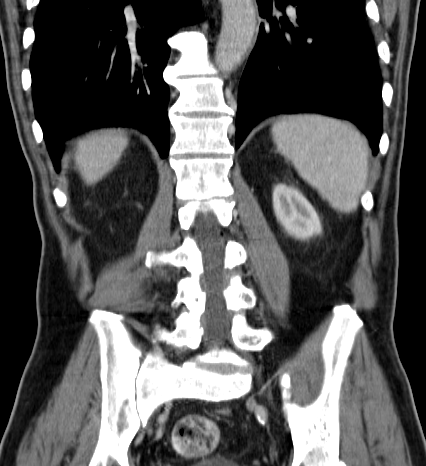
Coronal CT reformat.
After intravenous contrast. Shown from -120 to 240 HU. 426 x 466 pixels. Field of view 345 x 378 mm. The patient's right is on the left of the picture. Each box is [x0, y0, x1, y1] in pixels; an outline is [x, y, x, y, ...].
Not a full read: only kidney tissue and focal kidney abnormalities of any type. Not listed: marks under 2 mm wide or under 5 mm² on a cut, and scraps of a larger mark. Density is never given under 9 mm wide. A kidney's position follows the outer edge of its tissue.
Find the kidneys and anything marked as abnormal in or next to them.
No right kidney on this image. Left kidney tissue: outline [278, 182, 284, 182, 288, 185, 292, 185, 299, 189, 309, 200, 319, 215, 321, 221, 322, 233, 320, 235, 308, 240, 300, 240, 289, 235, 284, 230, 279, 223, 273, 208, 273, 187].
No focal abnormality is marked in the left kidney on this image.